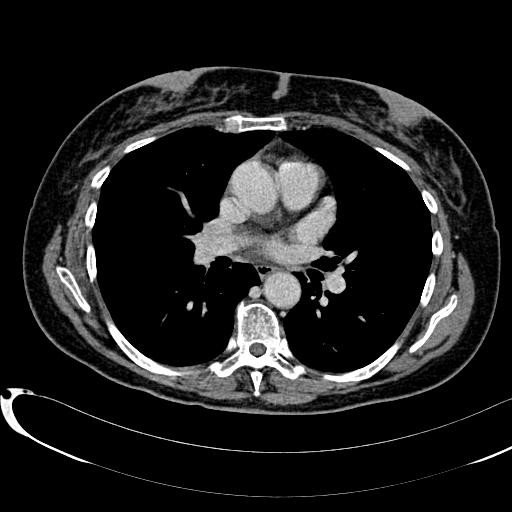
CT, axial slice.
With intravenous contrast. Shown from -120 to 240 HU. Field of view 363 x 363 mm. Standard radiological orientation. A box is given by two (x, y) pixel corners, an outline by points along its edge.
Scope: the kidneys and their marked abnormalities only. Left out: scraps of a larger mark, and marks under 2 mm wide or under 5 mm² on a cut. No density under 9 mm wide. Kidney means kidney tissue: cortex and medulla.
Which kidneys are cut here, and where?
This slice is about 13 cm above the level of the kidneys and shows no kidney.
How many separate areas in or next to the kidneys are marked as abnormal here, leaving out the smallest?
None.